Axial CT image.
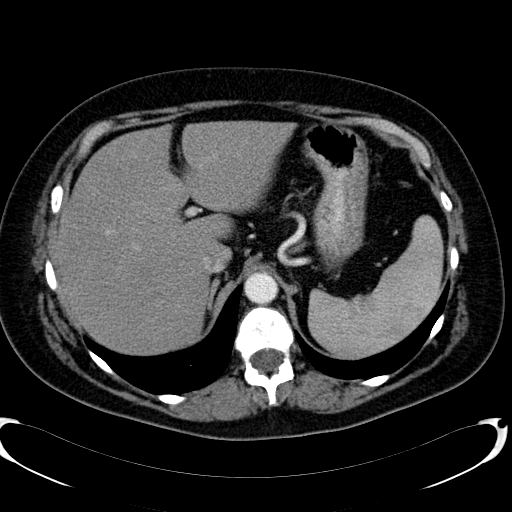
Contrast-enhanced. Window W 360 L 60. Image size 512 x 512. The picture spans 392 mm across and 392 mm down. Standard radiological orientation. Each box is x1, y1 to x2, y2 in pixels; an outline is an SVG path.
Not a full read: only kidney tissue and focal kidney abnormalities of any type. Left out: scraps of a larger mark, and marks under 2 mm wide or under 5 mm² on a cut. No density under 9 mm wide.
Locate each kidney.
No kidney is on this slice, which lies about 3 cm above the level of the kidneys.
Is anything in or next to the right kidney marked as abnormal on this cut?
No.
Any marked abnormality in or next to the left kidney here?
No.